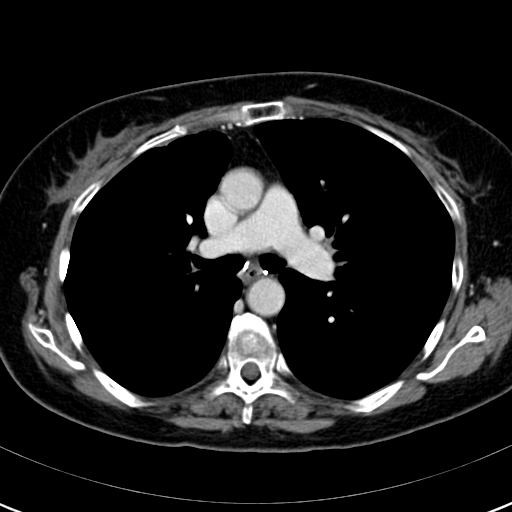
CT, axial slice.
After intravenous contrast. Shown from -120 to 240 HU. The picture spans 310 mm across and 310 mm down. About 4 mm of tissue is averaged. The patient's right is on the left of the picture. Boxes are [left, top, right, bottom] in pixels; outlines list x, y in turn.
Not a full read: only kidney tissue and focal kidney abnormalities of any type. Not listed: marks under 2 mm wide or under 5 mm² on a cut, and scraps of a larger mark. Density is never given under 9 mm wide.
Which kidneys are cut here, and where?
This slice is roughly 14 cm above the level of the kidneys and shows no kidney.
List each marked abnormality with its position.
None.